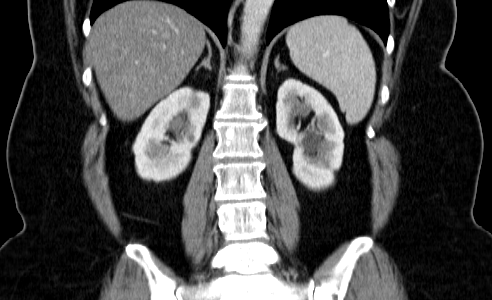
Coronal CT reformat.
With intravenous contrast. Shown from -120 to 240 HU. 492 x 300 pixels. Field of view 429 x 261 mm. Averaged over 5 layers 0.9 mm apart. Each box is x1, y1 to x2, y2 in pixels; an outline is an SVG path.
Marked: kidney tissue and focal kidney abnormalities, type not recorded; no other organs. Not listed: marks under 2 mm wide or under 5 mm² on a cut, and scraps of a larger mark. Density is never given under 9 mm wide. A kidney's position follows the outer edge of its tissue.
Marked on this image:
Right kidney tissue: outline M184 87H191L197 91L205 92L210 100V105L199 141L191 151L188 165L180 174L168 181L162 182L147 180L141 177L136 167V158L133 147L137 136L141 131L145 120L152 110L169 95Z. Left kidney tissue: outline M290 77L319 91L336 112L338 120L343 128L344 151L342 164L336 172L335 181L326 188H309L298 179L293 171V153L295 150V146L292 143L283 139L277 132L276 103L278 90L283 82Z.
[{"finding": "focal abnormality", "kidney": "right", "site": "medial part", "size": "8 x 7 mm", "location": "x1=186 y1=132 x2=196 y2=143"},
{"finding": "area marked in the renal sinus", "kidney": "left", "notes": "only its edge is cut here; lesion or part of the collecting system, not told apart", "location": "x1=304 y1=133 x2=322 y2=143"},
{"finding": "focal abnormality", "kidney": "left", "notes": "seen only at its margin on this cut", "location": "x1=318 y1=113 x2=328 y2=121"}]